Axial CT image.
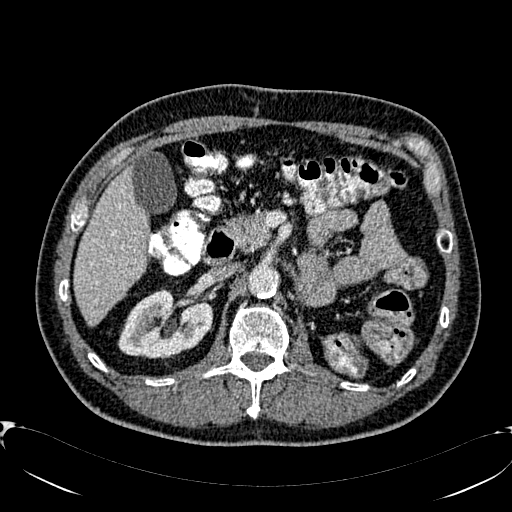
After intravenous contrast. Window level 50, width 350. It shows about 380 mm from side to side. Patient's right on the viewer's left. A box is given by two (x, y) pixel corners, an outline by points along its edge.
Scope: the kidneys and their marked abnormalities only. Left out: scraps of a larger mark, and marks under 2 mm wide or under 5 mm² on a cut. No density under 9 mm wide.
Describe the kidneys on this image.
Right kidney (117, 289)-(213, 358). The left renal fossa holds no kidney.
No abnormality is recorded in the right kidney on this cut.